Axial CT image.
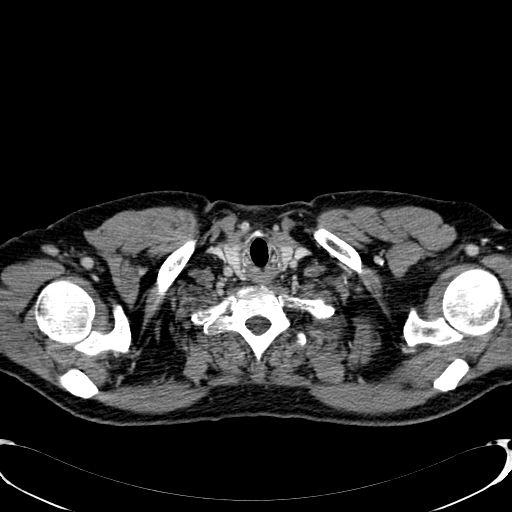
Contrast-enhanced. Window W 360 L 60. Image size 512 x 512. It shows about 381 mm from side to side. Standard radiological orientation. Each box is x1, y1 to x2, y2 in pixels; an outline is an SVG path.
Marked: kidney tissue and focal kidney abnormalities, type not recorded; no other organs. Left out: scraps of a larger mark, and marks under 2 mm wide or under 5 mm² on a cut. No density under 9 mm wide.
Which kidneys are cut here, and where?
No kidney is on this slice, which lies roughly 30 cm above the level of the kidneys.
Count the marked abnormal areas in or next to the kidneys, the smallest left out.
None.